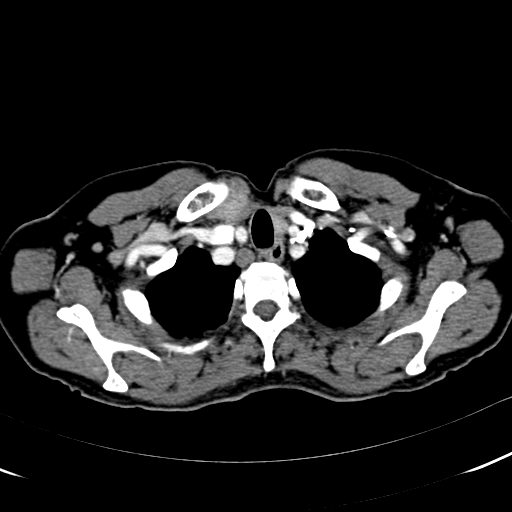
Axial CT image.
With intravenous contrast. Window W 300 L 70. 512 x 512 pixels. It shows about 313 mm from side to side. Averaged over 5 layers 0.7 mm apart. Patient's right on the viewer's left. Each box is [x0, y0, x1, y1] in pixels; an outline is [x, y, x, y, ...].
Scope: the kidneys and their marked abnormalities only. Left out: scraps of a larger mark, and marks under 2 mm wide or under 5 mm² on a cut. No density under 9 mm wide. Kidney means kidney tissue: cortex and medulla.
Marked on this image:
The slice lies above the level of the kidneys, by about 21 cm; no kidney tissue is cut.